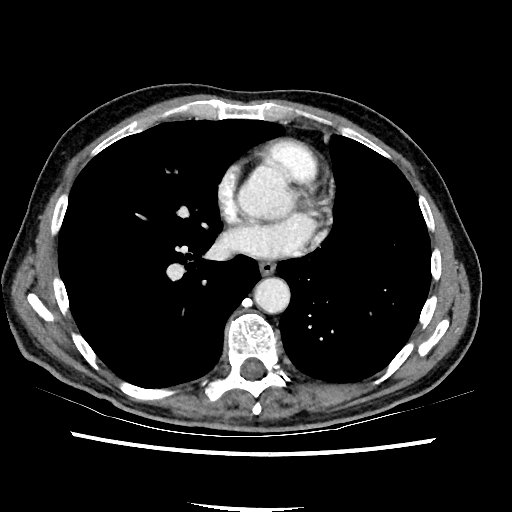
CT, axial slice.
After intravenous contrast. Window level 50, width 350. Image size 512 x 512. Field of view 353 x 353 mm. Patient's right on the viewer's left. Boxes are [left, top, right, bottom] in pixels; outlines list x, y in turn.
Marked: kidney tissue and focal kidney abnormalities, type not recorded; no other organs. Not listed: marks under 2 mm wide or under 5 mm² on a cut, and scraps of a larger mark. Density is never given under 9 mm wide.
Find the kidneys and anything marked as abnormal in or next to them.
The slice lies above the level of the kidneys, by about 9 cm; no kidney tissue is cut.